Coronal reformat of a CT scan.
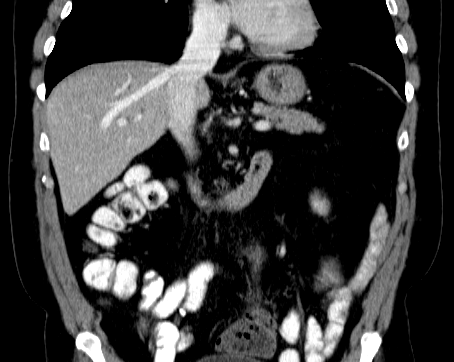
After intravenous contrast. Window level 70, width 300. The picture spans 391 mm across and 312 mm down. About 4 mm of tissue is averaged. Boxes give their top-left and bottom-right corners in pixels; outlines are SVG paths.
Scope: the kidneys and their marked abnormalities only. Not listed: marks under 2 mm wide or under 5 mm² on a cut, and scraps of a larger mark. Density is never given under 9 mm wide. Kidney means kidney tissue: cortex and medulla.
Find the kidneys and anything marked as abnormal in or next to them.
No right kidney on this image. Left kidney tissue: x1=309 y1=193 x2=329 y2=217.